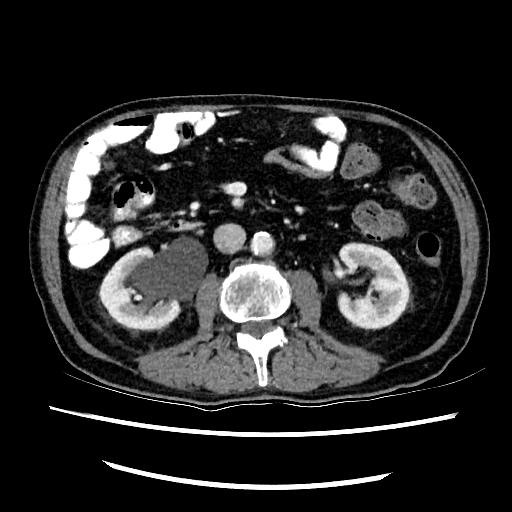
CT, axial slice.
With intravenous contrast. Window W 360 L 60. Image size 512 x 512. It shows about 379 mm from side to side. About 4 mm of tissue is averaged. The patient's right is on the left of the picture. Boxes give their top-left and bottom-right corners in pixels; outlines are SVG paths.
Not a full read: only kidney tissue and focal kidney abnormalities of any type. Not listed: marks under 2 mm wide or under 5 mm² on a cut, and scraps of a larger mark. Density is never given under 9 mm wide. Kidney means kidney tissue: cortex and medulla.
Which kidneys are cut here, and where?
Right kidney x1=98 y1=245 x2=182 y2=332. Left kidney tissue: x1=337 y1=240 x2=411 y2=332.
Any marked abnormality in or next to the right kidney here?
No. No focal abnormality is marked in the right kidney on this image.
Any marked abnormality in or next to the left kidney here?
No. No abnormality is recorded in the left kidney on this cut.